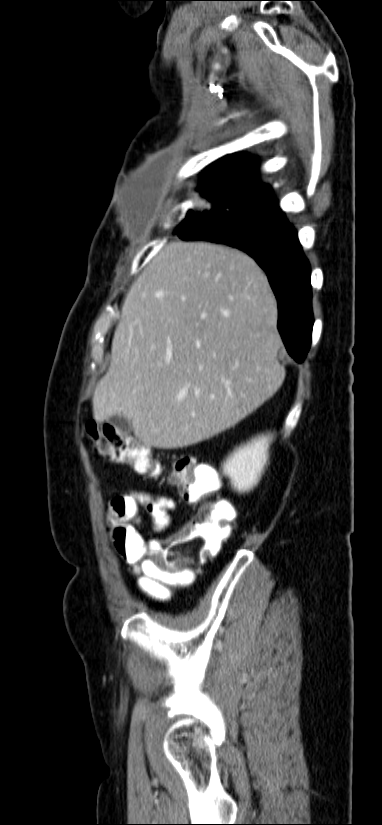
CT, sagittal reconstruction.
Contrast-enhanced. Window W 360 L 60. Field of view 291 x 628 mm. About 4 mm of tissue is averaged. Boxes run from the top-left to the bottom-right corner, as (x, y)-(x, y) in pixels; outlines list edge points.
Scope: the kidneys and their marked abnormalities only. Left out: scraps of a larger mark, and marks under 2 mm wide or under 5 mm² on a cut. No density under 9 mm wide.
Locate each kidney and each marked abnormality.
Right kidney tissue: (221, 435)-(270, 494).